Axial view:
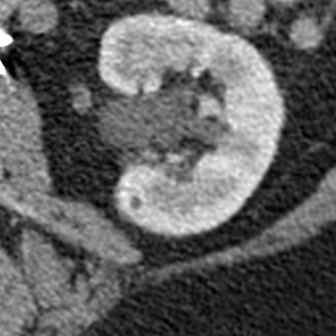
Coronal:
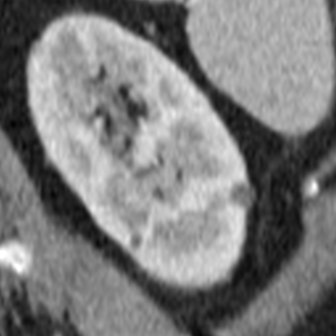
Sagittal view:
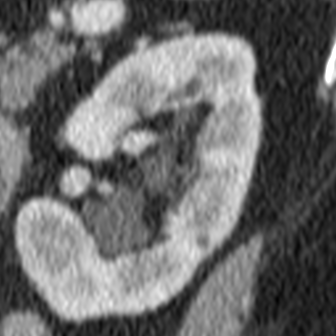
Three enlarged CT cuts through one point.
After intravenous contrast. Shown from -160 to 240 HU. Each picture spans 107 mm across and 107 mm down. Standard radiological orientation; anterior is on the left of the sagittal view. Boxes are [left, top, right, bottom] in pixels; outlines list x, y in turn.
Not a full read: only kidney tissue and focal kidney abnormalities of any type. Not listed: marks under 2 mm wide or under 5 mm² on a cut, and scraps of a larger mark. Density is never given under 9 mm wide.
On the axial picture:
Left kidney tissue: outline [134, 15, 175, 15, 180, 18, 203, 20, 206, 25, 218, 31, 237, 33, 243, 41, 260, 52, 263, 56, 263, 61, 267, 65, 270, 65, 273, 71, 273, 75, 281, 92, 281, 105, 287, 111, 286, 123, 283, 123, 281, 126, 276, 156, 273, 162, 266, 167, 257, 189, 251, 192, 244, 204, 220, 226, 174, 234, 170, 231, 148, 229, 145, 226, 129, 221, 128, 217, 121, 210, 118, 210, 115, 190, 118, 185, 118, 176, 123, 174, 123, 153, 126, 150, 132, 152, 138, 160, 143, 160, 151, 165, 165, 166, 165, 171, 170, 176, 175, 176, 180, 179, 193, 173, 194, 169, 210, 155, 215, 148, 215, 143, 220, 140, 221, 134, 226, 129, 226, 125, 223, 122, 223, 116, 226, 113, 226, 96, 223, 93, 223, 88, 209, 76, 197, 75, 193, 70, 173, 70, 169, 68, 162, 75, 148, 81, 144, 85, 144, 88, 135, 94, 113, 91, 102, 80, 99, 75, 99, 50, 102, 46, 102, 37, 107, 34, 116, 20, 129, 18].
Marked area at the sinus of the left kidney, outline [182, 91, 191, 92, 197, 98, 199, 102, 197, 116, 203, 120, 210, 121, 215, 129, 212, 139, 207, 144, 189, 144, 182, 139, 167, 139, 153, 147, 142, 147, 131, 141, 127, 132, 122, 136, 113, 136, 104, 126, 107, 111, 118, 102, 125, 99, 166, 99]; like every area marked in the sinus, possibly part of the collecting system rather than a lesion; attenuation near 10 HU, lower than the kidney tissue beside it (about 105 HU). Left renal focal lesion, at [129, 193, 143, 212]; smaller than 5 mm in this plane.
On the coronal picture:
The left renal parenchyma is at [25, 9, 253, 289].
Left renal focal lesion, at [129, 233, 143, 251]; under 5 mm on this cut. The left kidney has a focal lesion of 8 x 7 mm, lateral middle third, outline [245, 180, 251, 182, 253, 186, 253, 200, 252, 205, 249, 207, 243, 207, 232, 200, 232, 192, 235, 186, 237, 184, 242, 183].
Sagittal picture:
Left kidney tissue: outline [187, 32, 225, 33, 235, 39, 241, 40, 249, 50, 256, 66, 255, 87, 260, 100, 260, 139, 255, 158, 255, 168, 250, 177, 239, 216, 221, 246, 197, 269, 189, 283, 179, 294, 170, 298, 164, 305, 137, 316, 99, 316, 89, 320, 68, 320, 56, 314, 49, 307, 44, 298, 31, 284, 25, 270, 20, 265, 15, 242, 18, 214, 28, 202, 37, 197, 51, 196, 56, 200, 64, 202, 71, 211, 75, 212, 85, 234, 93, 241, 105, 258, 115, 258, 126, 254, 138, 253, 150, 248, 163, 237, 168, 217, 178, 208, 182, 197, 195, 180, 198, 170, 197, 140, 201, 128, 210, 112, 209, 103, 198, 97, 187, 87, 174, 90, 167, 96, 161, 106, 150, 107, 139, 113, 135, 122, 119, 137, 114, 153, 105, 159, 85, 158, 63, 143, 62, 132, 68, 117, 80, 101, 93, 92, 100, 81, 108, 75, 120, 60, 126, 58, 132, 51, 141, 46, 150, 45, 154, 42, 163, 41, 180, 33].
Area marked in the left renal sinus, outline [152, 150, 177, 151, 173, 157, 173, 167, 167, 171, 176, 181, 169, 185, 177, 191, 154, 192, 142, 200, 142, 204, 148, 210, 135, 214, 137, 220, 143, 220, 149, 223, 147, 228, 149, 238, 143, 243, 142, 248, 126, 253, 107, 252, 107, 247, 100, 242, 101, 237, 96, 233, 96, 228, 90, 224, 95, 212, 103, 211, 107, 208, 104, 203, 110, 195, 100, 189, 118, 186, 122, 179, 131, 175, 134, 161, 146, 158]. Marked area at the sinus of the left kidney, at point (184, 126); drawn on only a few slices. The left kidney has a focal lesion of 5 x 5 mm, posterior part, at [194, 233, 212, 251].
Axial [129, 193, 143, 212], coronal [129, 233, 143, 251] and sagittal [194, 233, 212, 251] show the same focal lesion: left kidney, posteromedial middle third, axial size under 5 mm.